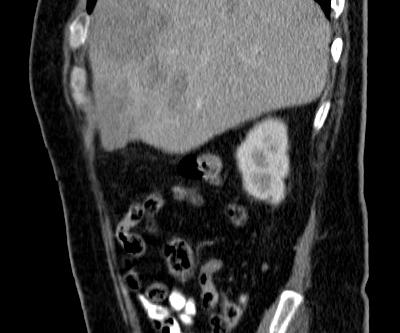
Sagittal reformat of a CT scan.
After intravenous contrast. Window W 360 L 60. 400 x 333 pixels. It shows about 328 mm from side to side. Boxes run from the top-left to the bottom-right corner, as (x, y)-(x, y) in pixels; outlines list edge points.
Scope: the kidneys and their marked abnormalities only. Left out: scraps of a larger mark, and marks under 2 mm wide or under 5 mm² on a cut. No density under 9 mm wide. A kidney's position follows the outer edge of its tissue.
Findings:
Right kidney tissue: (234, 117)-(292, 206).
No focal abnormality is recorded in the right kidney on this cut.